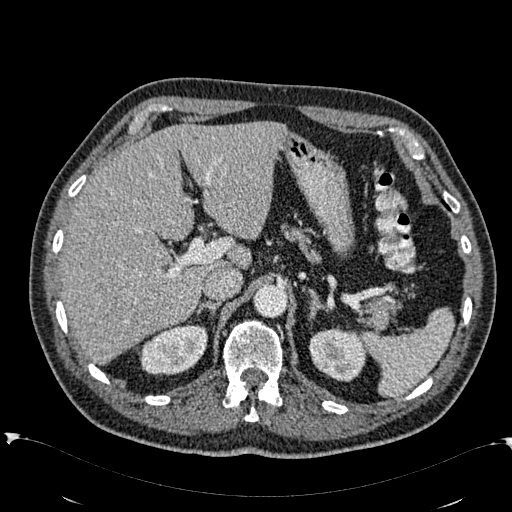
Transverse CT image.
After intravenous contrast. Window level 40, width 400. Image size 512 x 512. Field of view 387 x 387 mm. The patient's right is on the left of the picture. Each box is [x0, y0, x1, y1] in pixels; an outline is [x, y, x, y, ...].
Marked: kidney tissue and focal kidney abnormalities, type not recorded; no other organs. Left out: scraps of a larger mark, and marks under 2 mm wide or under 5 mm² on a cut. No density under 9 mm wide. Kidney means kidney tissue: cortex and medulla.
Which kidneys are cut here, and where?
The right renal parenchyma is at [140, 324, 208, 376]; the slice crosses its upper pole. Left kidney [308, 327, 367, 383]; the slice crosses its upper pole.
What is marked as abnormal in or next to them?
No focal abnormality is marked in either kidney on this image.